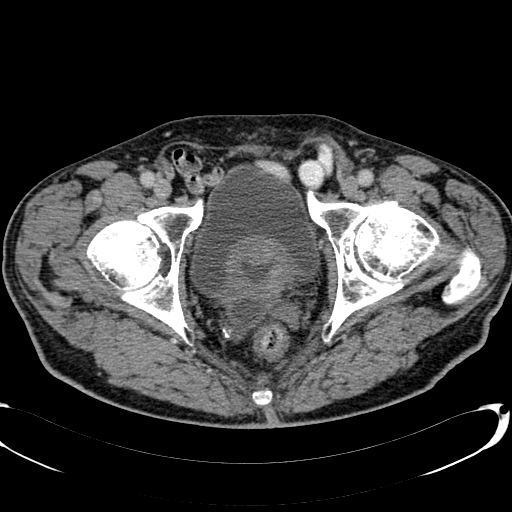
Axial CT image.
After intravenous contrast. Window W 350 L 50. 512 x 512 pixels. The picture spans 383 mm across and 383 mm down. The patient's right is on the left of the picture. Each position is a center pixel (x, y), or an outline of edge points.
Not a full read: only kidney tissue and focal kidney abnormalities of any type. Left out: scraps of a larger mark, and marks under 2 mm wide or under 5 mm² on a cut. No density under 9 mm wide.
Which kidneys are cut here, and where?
No kidney is on this slice, which lies about 10 cm below the level of the kidneys.
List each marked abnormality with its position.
None.